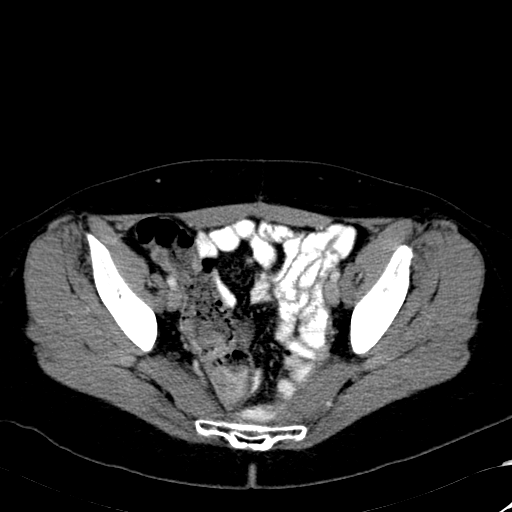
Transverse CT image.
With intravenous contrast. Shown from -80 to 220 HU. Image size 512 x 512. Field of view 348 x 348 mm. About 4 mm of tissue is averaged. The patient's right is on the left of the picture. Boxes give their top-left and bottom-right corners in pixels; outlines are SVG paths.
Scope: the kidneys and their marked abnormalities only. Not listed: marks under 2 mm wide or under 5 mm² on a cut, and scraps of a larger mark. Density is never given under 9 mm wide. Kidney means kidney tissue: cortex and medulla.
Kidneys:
The slice lies below the level of the kidneys, by about 9 cm; no kidney tissue is cut.